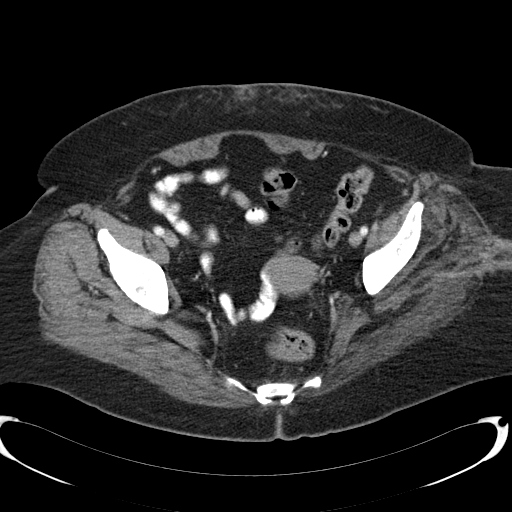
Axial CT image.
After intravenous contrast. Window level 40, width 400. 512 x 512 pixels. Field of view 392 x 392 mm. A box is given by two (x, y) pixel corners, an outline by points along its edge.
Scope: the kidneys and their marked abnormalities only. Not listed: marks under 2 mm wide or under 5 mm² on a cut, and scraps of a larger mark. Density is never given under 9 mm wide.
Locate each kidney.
The slice lies below the level of the kidneys, by roughly 15 cm; no kidney tissue is cut.
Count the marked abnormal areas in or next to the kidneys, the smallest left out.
None.